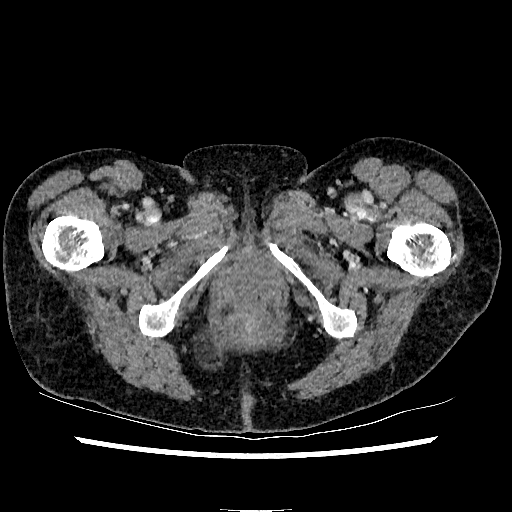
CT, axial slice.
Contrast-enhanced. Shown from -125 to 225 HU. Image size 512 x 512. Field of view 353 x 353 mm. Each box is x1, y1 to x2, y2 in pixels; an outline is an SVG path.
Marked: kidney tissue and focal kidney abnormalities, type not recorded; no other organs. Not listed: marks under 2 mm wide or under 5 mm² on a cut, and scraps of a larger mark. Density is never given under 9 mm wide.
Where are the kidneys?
No kidney is on this slice, which lies about 20 cm below the level of the kidneys.
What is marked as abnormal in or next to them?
None.